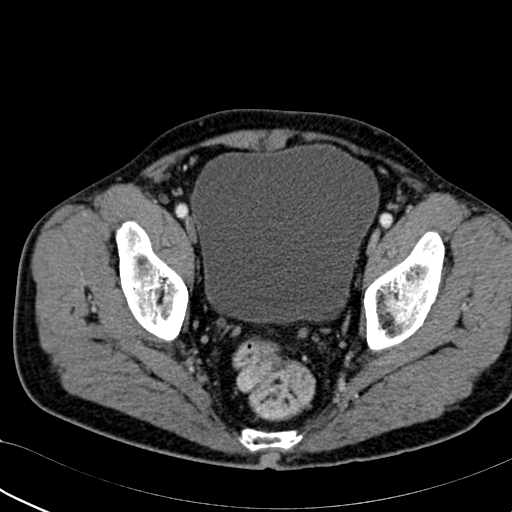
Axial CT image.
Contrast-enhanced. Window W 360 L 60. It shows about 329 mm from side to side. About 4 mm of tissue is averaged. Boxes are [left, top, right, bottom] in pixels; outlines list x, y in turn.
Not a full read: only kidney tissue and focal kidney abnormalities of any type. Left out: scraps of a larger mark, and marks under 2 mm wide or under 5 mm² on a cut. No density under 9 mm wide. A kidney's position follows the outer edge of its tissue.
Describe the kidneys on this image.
This slice is about 14 cm below the level of the kidney and shows no kidney.